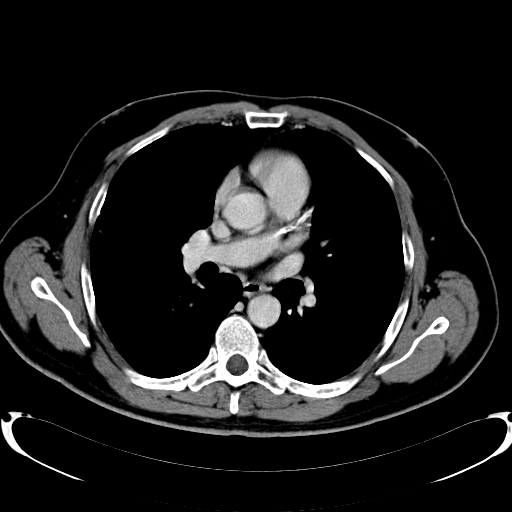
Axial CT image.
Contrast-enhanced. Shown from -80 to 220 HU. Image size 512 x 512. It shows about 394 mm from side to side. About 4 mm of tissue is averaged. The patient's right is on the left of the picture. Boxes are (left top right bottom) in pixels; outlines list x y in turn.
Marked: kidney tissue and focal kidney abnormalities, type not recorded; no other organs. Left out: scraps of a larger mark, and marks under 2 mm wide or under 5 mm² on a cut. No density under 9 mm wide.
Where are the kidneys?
The slice lies above the level of the kidneys, by roughly 14 cm; no kidney tissue is cut.
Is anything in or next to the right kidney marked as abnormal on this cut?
No.
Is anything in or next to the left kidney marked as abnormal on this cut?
No.